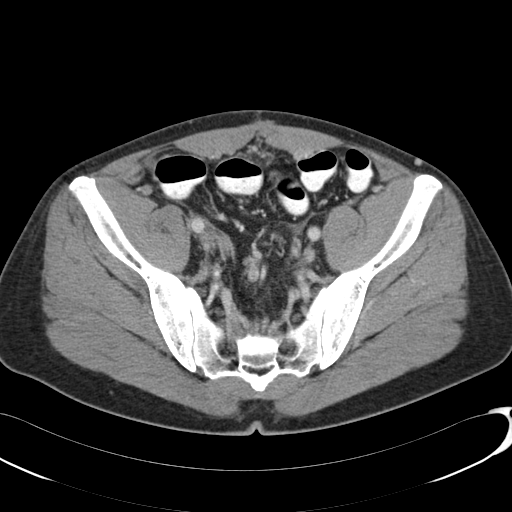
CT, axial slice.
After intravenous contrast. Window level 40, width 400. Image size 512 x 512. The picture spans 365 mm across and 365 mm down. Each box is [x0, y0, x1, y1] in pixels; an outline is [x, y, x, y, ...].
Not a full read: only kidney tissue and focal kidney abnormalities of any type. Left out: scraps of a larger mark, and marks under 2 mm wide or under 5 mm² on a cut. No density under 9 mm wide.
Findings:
This slice is roughly 12 cm below the level of the kidneys and shows no kidney.